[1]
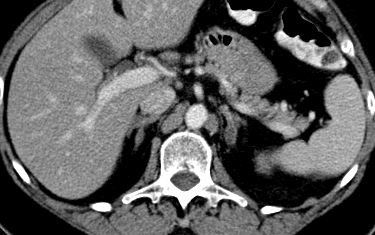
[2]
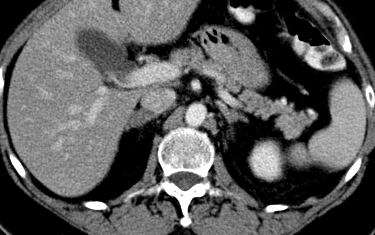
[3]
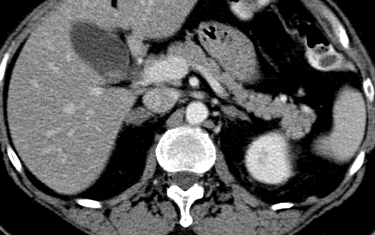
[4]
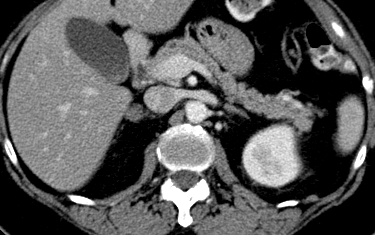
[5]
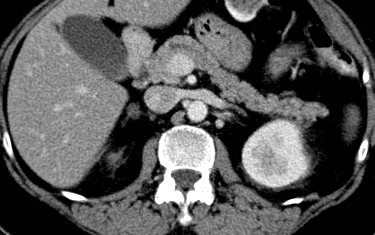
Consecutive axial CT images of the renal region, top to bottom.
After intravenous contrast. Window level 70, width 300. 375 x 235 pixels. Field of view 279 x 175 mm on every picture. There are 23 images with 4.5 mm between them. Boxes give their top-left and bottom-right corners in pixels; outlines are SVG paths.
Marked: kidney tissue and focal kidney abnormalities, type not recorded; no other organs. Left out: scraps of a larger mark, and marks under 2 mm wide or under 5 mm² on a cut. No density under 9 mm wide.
Left kidney: first seen on image 1. Right kidney: first seen on image 5. Image 4: left kidney x1=241 y1=123 x2=304 y2=189. Images 1 to 5: no focal lesion recorded.
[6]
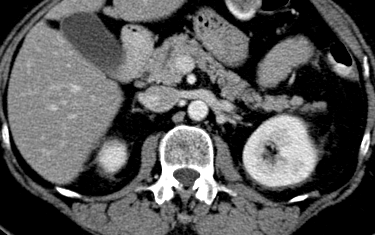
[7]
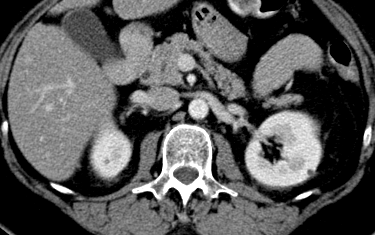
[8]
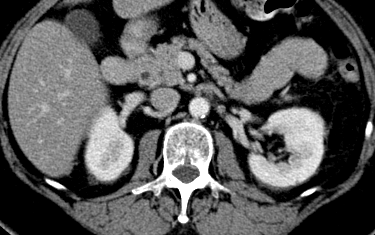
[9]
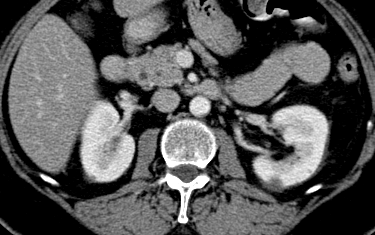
Image 9: right kidney x1=79 y1=100 x2=137 y2=184 and left kidney outline M291 106H310L317 109L320 113L325 115L327 129L329 124V133L327 134L322 160L317 170L309 179L303 181L302 183H299L298 185L292 186L290 189L282 191V187L284 186L282 182L278 178L275 177L272 178L269 181H262V179L256 174L255 170L253 169V160L256 157H263L271 161H283L295 153L294 147L286 144L283 135L275 128L274 124L272 123V115L279 110Z. 5 mm focal lesion of the left kidney, posterolateral part, at the junction of the mid portion and upper pole, seen on image 7, x1=307 y1=168 x2=315 y2=177. Focal lesion of the right kidney, 9 mm, seen from image 8 to 9; on image 8 it is at x1=87 y1=173 x2=99 y2=186. Another focal lesion on the left continues beyond image 9.
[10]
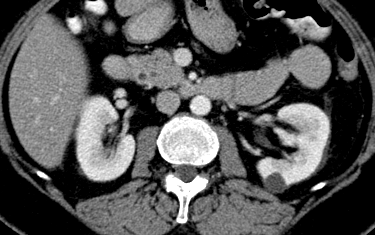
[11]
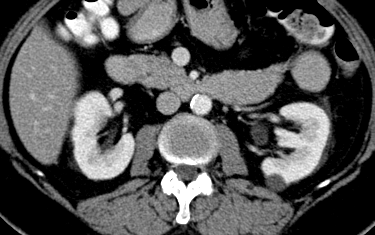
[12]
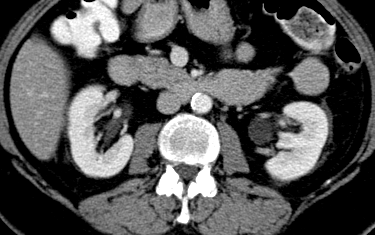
Image 10: right kidney x1=75 y1=95 x2=138 y2=183 and left kidney outline M296 103H309L310 105L319 107L326 114L329 120L330 132L327 138L325 148L322 151L321 161L319 162L317 169L307 179L299 181L298 183L287 188L284 179L277 172H275L266 178L262 177V174L259 172L258 164L259 161L263 158L270 157L275 158L276 160H282L283 158L291 156L297 150L296 147L283 143L280 140V135L284 132L297 133L298 130L290 123L280 121L278 117V111L284 106L295 105Z. Focal lesion of the left kidney, posteromedial part, at the junction of the mid portion and upper pole, 19 mm, on images 9 to 12, widest on image 10 at outline M274 172L280 173L287 184V189L282 193L278 194H273L267 191L263 187L262 181L263 177L265 178L268 175H270Z; about 15 HU inside, close to water in density.
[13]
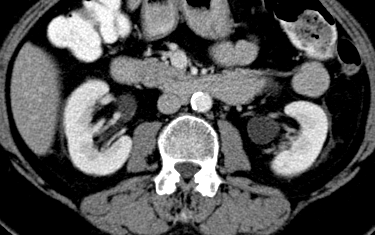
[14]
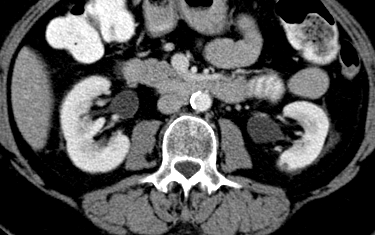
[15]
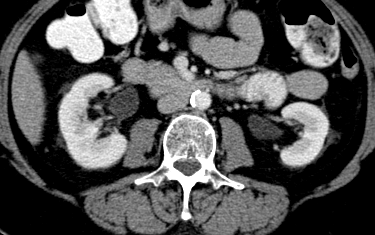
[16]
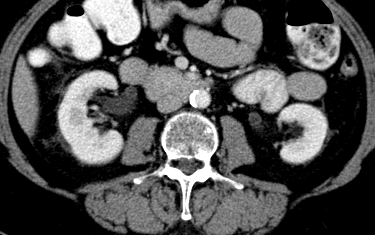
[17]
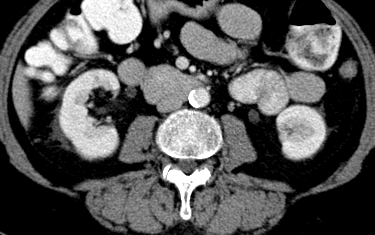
On image 14, right kidney x1=59 y1=74 x2=131 y2=174 and left kidney x1=277 y1=99 x2=331 y2=175. 6 mm focal lesion of the left kidney, posteromedial mid portion, on image 14 at x1=282 y1=162 x2=289 y2=170.
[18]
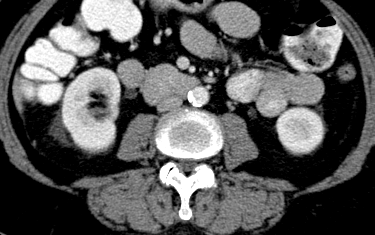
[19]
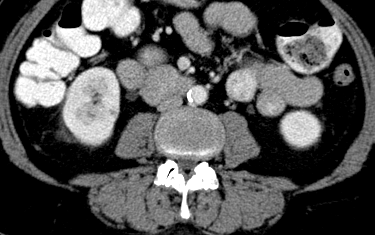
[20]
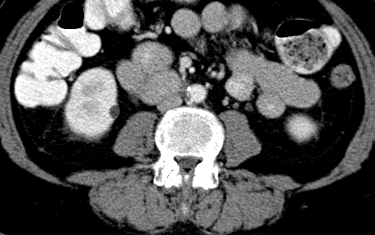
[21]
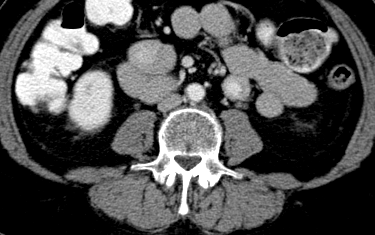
On image 20, right kidney outline M92 68H103L104 70L110 72L112 77L114 78L116 86L115 102L118 105L113 106L109 111L110 115L114 118L111 123L110 128L102 136L99 137H88L85 134L76 132V130L73 128L71 122L67 117V106L69 99L71 98L73 85L75 84L77 78L81 74L88 70H91Z and left kidney x1=285 y1=115 x2=319 y2=143. The right kidney has a focal lesion of 10 mm, on images 19 to 21, widest on image 20 at x1=108 y1=104 x2=121 y2=120. The left kidney ends on image 20.
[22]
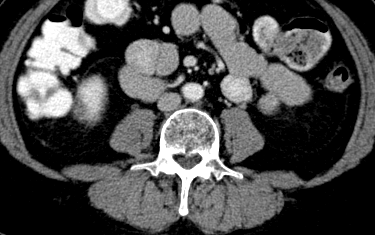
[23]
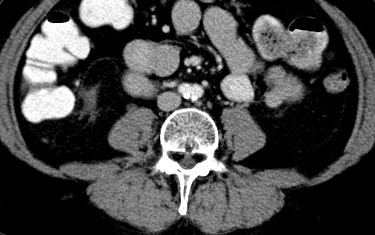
On image 22, right kidney x1=76 y1=74 x2=108 y2=124. Right kidney: last seen on image 22.
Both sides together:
The right kidney has about 120 mL of tissue and two marked focal lesions seen on these images.
The left kidney measures about 10 cm from pole to pole (tissue volume about 120 mL), with three marked focal lesions seen on these images.